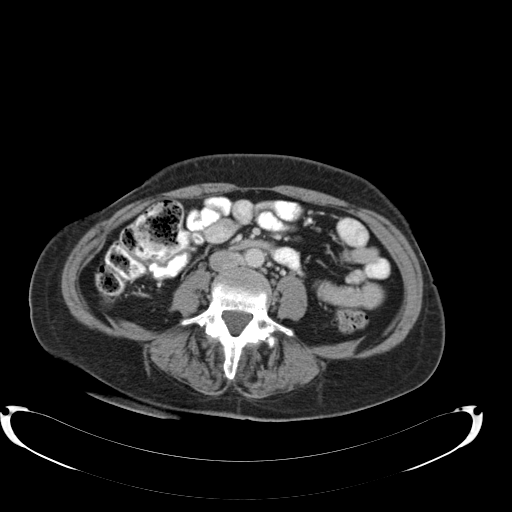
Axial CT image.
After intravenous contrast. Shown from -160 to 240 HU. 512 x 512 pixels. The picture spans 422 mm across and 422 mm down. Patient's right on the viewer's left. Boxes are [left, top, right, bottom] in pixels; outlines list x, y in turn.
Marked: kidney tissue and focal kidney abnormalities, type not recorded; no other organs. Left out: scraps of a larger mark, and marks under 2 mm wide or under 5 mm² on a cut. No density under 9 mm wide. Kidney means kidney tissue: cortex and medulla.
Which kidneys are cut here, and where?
This slice is less than 3 cm below the level of the kidneys and shows no kidney.
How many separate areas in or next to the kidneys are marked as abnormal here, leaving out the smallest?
None.